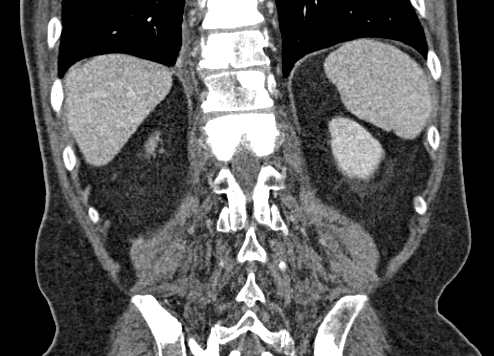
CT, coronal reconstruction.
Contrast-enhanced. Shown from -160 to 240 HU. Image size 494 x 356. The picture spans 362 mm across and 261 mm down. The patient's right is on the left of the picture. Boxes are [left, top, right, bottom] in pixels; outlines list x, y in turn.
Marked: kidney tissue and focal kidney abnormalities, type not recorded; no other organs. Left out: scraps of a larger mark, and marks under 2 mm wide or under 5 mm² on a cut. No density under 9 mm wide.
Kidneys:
The right renal parenchyma is at [145, 140, 155, 151]. Left kidney [327, 116, 386, 183].
No focal abnormality is marked in either kidney on this image.